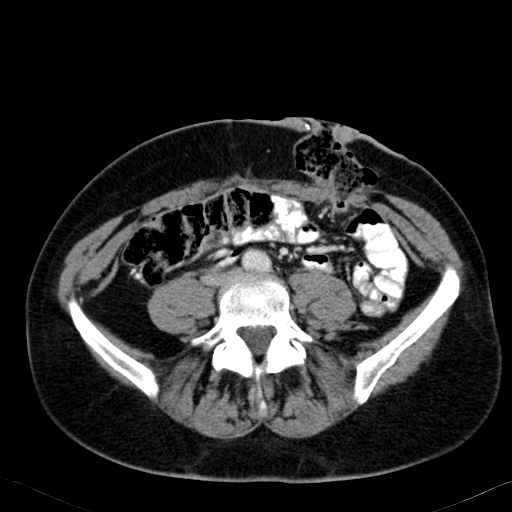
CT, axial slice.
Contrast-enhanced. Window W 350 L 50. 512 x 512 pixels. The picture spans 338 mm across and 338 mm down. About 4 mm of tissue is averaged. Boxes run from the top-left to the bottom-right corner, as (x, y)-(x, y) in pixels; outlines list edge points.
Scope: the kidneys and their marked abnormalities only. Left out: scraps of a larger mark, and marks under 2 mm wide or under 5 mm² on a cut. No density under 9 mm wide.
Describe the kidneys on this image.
The slice lies below the level of the kidneys, by roughly 3 cm; no kidney tissue is cut.